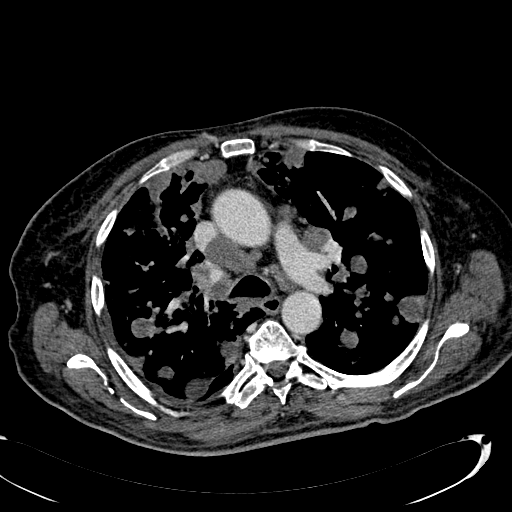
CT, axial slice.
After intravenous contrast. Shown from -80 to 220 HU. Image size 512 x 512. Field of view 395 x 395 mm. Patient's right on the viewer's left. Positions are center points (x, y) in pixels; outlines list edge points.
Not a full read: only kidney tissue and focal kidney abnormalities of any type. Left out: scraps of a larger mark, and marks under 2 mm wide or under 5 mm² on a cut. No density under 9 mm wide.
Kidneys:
This slice is roughly 16 cm above the level of the kidneys and shows no kidney.